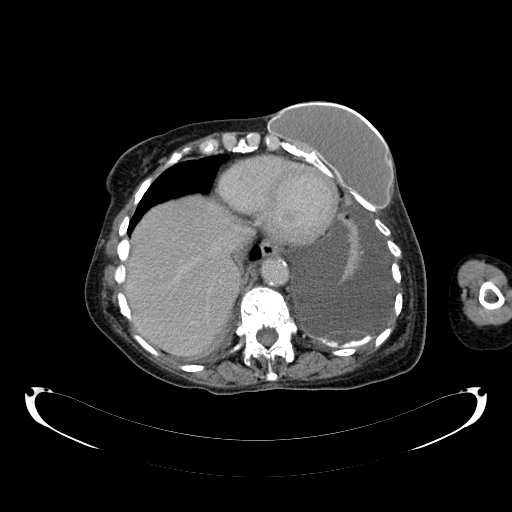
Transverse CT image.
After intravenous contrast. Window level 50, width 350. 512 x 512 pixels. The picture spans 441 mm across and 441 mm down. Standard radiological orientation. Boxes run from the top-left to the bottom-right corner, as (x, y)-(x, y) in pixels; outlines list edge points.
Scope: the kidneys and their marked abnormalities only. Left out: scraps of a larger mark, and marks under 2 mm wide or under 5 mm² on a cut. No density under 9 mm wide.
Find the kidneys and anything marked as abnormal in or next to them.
This slice is less than 3 cm above the level of the kidneys and shows no kidney.